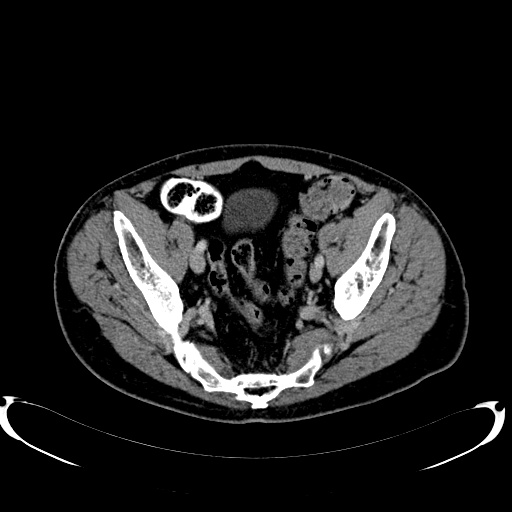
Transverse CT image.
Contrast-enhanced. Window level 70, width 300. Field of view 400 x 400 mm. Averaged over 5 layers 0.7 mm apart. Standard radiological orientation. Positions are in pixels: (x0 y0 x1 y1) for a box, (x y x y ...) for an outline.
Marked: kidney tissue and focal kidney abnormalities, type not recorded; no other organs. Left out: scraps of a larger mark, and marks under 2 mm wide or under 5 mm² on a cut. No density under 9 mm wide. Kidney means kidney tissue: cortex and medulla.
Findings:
The slice lies below the level of the kidneys, by about 12 cm; no kidney tissue is cut.